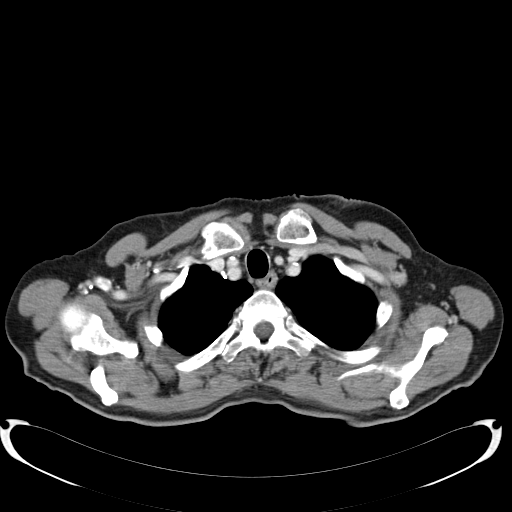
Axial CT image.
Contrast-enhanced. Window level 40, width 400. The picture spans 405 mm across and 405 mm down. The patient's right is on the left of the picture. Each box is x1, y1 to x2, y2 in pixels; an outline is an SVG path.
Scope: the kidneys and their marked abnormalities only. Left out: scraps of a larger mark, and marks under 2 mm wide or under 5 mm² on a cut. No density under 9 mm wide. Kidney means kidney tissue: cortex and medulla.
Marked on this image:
The slice lies above the level of the kidney, by roughly 27 cm; no kidney tissue is cut.